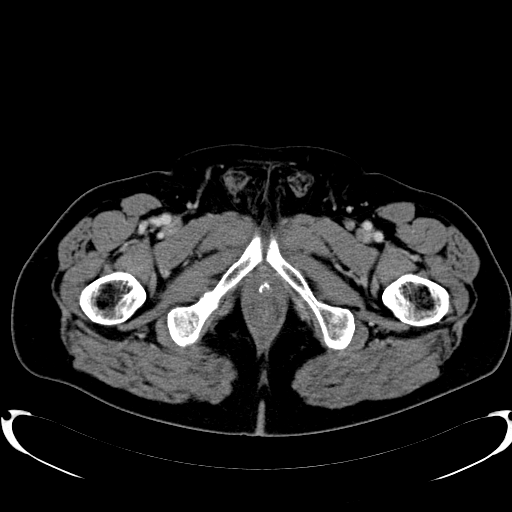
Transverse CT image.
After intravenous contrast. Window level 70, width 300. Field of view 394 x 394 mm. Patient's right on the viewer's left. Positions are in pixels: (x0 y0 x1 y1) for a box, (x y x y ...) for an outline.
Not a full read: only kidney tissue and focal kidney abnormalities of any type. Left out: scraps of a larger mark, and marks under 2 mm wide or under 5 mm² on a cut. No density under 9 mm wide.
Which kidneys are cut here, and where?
The slice lies below the level of the kidneys, by roughly 22 cm; no kidney tissue is cut.
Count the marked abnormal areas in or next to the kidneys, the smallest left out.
None.